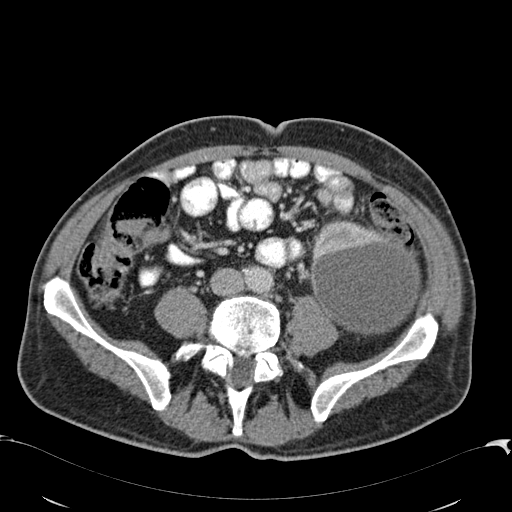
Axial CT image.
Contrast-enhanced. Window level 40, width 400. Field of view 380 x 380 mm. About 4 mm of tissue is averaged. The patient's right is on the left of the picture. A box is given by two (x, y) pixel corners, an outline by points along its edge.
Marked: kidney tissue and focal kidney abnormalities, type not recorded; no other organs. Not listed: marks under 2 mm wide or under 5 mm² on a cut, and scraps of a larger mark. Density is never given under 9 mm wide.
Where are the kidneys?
The right kidney is not seen on this cut. Left kidney tissue: outline (331, 223) (353, 224) (385, 239) (376, 242) (362, 243) (358, 245) (349, 246) (343, 249) (337, 249) (326, 254) (321, 254) (315, 257) (317, 236) (325, 226).
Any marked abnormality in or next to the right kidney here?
No.
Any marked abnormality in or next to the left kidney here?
Yes. Lesion of the left kidney, 82 by 74 mm, outline (379, 240) (392, 241) (404, 247) (413, 255) (417, 262) (420, 270) (420, 281) (418, 285) (418, 295) (414, 302) (413, 309) (401, 325) (393, 330) (384, 333) (369, 333) (341, 327) (332, 322) (321, 307) (313, 291) (311, 286) (311, 265) (313, 260) (320, 254) (325, 254) (336, 249) (342, 249) (348, 246) (357, 245) (361, 243) (375, 242); average density 20 HU, hypodense to the adjacent parenchyma (100 HU).